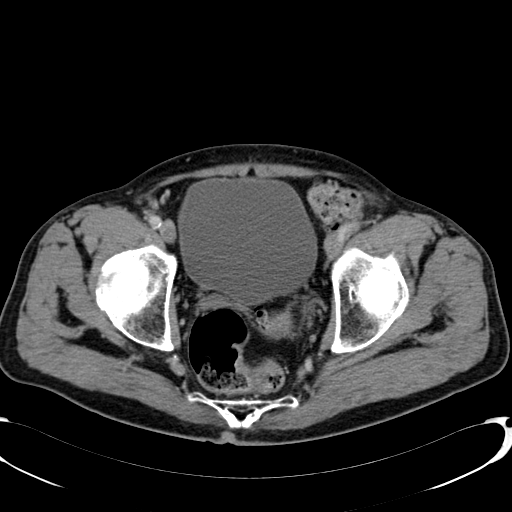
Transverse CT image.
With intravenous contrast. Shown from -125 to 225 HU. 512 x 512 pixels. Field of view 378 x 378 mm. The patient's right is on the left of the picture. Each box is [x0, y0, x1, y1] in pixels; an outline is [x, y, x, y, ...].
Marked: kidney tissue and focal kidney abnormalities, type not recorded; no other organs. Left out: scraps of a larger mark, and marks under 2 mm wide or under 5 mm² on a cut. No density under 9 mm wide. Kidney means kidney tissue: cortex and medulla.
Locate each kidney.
The slice lies below the level of the kidneys, by roughly 12 cm; no kidney tissue is cut.
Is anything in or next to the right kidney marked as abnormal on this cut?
No.
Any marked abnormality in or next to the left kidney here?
No.